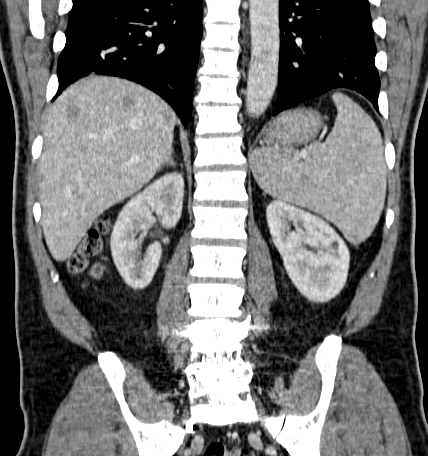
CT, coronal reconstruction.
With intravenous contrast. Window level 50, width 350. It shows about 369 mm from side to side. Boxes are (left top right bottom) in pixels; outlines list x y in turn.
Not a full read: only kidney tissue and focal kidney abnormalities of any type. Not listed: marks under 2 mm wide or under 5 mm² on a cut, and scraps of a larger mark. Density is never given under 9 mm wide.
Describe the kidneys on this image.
The right renal parenchyma is at (109 172 186 293). The left renal parenchyma is at (265 198 351 305).
Lesion of the left kidney, lateral middle third, 8 x 7 mm, at (330 239 341 250).
No lesion is recorded in the right kidney on this cut.